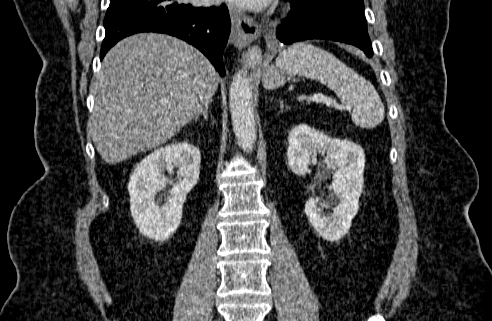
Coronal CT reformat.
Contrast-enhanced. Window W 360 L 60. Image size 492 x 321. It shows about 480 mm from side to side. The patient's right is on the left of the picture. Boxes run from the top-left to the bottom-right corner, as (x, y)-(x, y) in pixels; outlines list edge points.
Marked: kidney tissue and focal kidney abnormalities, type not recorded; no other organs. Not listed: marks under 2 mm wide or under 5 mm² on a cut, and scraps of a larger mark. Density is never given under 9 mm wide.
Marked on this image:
Right kidney (126, 142)-(202, 242). Left kidney (286, 124)-(367, 243).
No lesion is recorded in either kidney on this cut.